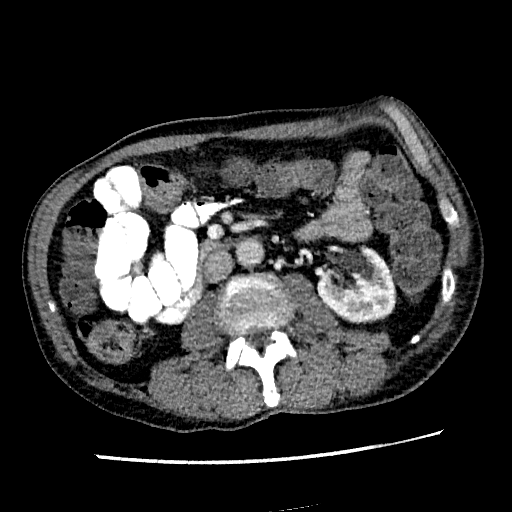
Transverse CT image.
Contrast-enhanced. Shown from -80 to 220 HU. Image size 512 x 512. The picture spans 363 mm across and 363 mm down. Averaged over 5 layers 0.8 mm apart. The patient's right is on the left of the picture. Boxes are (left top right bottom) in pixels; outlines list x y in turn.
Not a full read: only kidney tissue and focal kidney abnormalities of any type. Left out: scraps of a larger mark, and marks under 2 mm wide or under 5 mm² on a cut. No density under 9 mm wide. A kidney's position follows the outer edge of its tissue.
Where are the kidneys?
The right kidney ends at about this level. Left kidney tissue: outline (364 248 369 248 375 251 387 266 393 279 393 285 395 289 395 306 394 309 393 307 391 311 381 319 357 322 346 319 333 311 324 302 318 293 318 282 319 283 324 276 327 276 334 283 342 286 347 286 357 279 366 281 369 280 372 277 373 273 368 263 368 260 362 252); the slice crosses its interpolar region.
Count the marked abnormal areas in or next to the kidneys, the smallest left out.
None.
The left kidney shows no marked abnormality here.